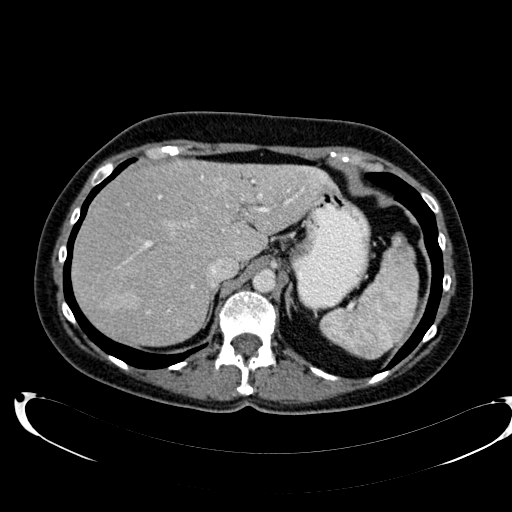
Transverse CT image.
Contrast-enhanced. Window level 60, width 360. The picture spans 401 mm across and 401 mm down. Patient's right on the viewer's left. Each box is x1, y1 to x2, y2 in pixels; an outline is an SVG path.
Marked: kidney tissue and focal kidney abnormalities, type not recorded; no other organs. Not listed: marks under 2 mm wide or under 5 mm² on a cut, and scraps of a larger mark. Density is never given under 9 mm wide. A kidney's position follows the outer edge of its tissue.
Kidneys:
This slice is less than 3 cm above the level of the kidneys and shows no kidney.